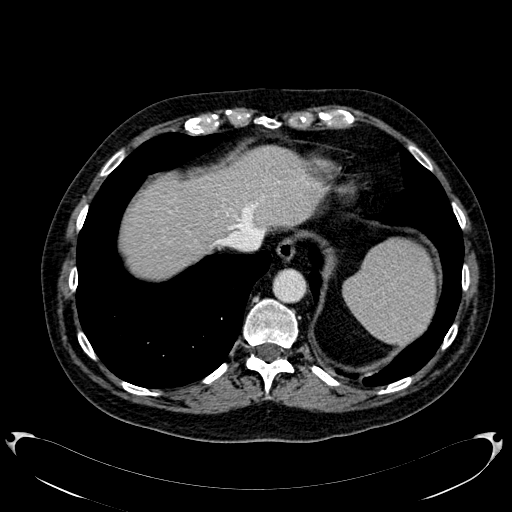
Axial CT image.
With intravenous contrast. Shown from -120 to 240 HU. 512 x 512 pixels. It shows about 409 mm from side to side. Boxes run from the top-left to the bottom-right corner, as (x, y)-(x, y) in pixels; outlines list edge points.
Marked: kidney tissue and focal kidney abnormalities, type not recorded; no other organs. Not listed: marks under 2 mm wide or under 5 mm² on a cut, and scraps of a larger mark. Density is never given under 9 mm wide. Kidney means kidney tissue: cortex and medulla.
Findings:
This slice is less than 3 cm above the level of the kidneys and shows no kidney.